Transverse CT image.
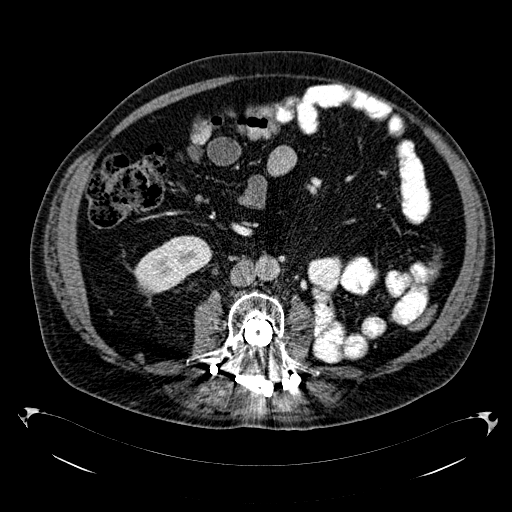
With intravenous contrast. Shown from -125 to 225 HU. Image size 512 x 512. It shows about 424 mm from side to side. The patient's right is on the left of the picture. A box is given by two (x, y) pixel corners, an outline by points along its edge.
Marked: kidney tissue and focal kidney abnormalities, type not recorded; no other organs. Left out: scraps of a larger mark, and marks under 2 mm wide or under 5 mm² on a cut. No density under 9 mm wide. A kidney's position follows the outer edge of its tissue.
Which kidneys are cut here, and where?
Right kidney tissue: (134, 235)-(213, 294), cut through its lower pole. The left kidney is not seen on this cut.
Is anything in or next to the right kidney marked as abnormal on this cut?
No. The right kidney shows no marked focal lesion here.
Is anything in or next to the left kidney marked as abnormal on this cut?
No.